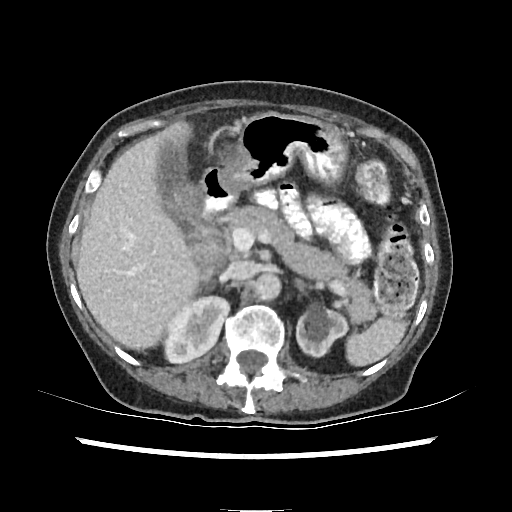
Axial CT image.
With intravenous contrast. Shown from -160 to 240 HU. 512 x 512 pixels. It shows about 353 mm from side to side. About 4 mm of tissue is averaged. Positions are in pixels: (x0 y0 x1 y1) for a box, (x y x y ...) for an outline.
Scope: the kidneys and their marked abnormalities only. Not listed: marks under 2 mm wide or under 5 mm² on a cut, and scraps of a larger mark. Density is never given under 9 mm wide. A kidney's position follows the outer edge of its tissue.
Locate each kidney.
The right renal parenchyma is at (164 294 231 366), cut through its upper pole. The left renal parenchyma is at (294 308 350 359).
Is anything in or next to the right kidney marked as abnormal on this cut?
No. No focal abnormality is marked in the right kidney on this image.
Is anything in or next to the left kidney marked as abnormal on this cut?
No. The left kidney shows no marked lesion here.